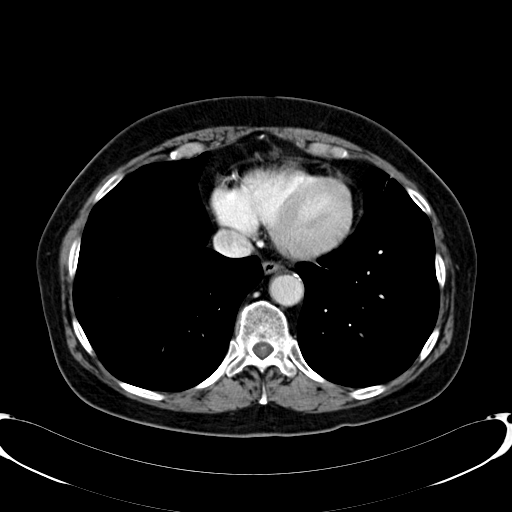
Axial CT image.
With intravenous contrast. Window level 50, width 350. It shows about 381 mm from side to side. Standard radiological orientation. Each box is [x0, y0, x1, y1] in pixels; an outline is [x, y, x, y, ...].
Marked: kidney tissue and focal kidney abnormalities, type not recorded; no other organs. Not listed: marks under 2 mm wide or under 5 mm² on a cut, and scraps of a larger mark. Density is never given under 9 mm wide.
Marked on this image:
This slice is about 5 cm above the level of the kidney and shows no kidney.